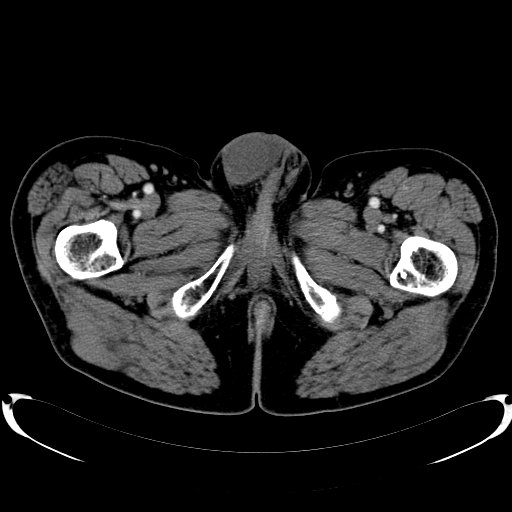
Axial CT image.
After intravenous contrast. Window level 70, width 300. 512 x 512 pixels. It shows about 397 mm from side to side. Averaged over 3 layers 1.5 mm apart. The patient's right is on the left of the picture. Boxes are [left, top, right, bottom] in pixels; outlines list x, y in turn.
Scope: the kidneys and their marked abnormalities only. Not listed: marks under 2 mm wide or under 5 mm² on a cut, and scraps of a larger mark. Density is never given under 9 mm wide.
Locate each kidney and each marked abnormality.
No kidney is on this slice, which lies about 23 cm below the level of the kidneys.